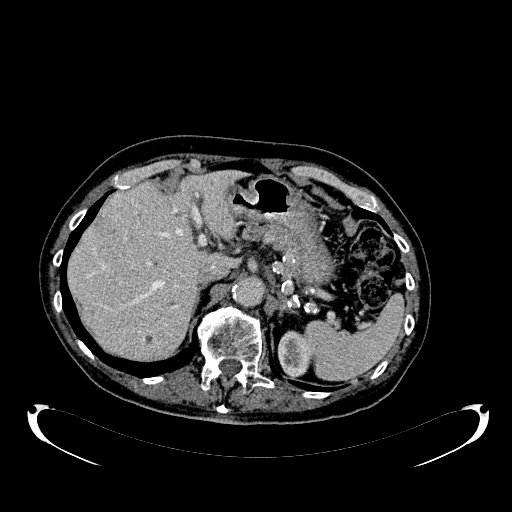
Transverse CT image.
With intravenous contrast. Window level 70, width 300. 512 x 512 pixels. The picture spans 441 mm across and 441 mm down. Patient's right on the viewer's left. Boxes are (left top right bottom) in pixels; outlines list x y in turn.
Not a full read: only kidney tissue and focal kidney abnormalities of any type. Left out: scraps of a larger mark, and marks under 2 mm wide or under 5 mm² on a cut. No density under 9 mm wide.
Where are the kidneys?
The right kidney is not seen on this cut. The left renal parenchyma is at (275 329 312 379), at the level of its upper pole.
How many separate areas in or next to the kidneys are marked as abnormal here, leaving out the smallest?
None.
No focal lesion is recorded in the left kidney on this cut.